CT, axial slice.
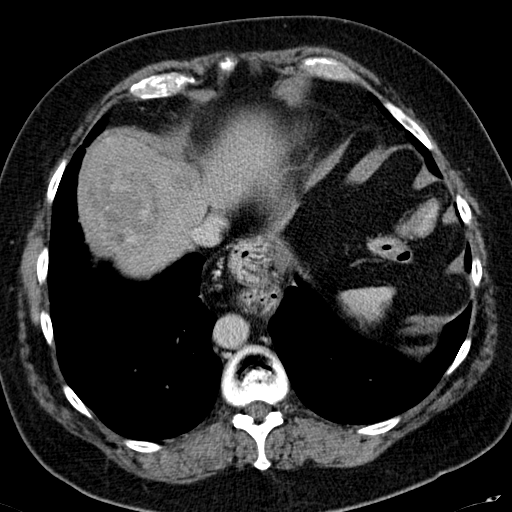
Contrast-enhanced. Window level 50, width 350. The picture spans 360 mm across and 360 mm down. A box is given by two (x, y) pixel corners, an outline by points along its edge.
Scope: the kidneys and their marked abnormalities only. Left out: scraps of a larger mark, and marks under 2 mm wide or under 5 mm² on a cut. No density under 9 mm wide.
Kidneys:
The slice lies above the level of the kidneys, by about 5 cm; no kidney tissue is cut.